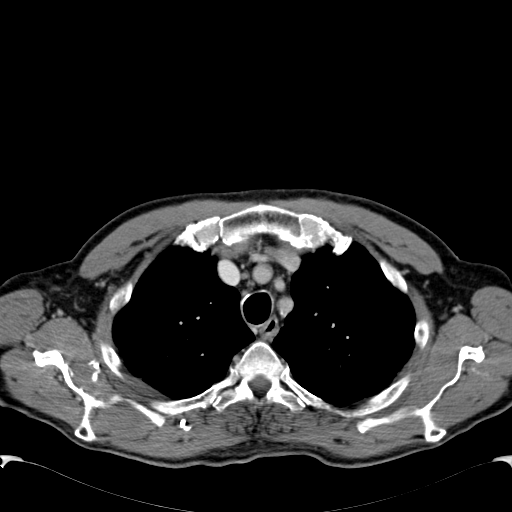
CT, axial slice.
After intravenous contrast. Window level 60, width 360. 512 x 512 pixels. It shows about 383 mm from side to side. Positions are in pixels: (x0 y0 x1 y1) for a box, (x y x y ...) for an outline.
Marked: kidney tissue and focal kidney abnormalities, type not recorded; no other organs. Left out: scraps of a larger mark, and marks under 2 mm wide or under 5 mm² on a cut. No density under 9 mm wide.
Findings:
No kidney is on this slice, which lies about 21 cm above the level of the kidneys.